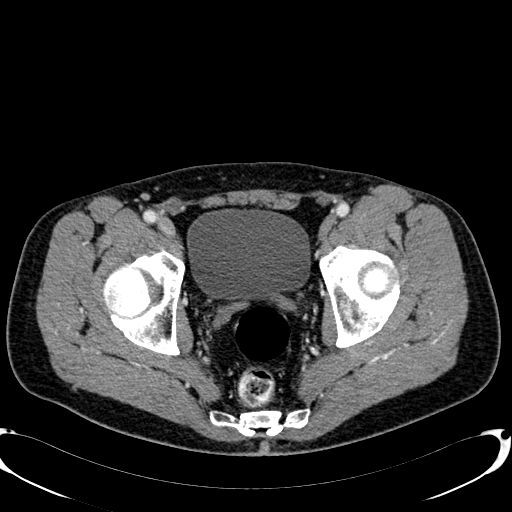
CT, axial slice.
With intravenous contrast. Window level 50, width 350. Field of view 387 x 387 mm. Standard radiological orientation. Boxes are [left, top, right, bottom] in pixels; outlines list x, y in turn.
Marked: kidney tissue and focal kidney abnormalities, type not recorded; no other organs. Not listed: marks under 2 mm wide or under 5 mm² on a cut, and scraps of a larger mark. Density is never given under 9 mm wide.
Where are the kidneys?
No kidney is on this slice, which lies roughly 20 cm below the level of the kidney.
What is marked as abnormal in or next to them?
None.